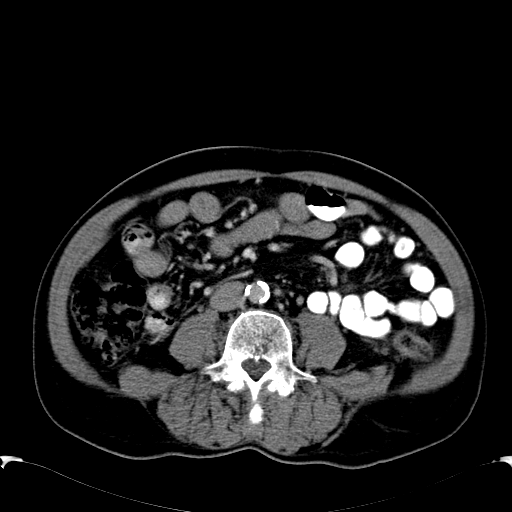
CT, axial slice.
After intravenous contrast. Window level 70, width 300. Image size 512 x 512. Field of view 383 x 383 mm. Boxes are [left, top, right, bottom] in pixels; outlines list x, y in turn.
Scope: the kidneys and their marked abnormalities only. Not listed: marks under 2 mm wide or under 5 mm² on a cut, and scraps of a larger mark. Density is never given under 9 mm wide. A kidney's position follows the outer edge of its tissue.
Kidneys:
This slice is less than 3 cm below the level of the kidneys and shows no kidney.